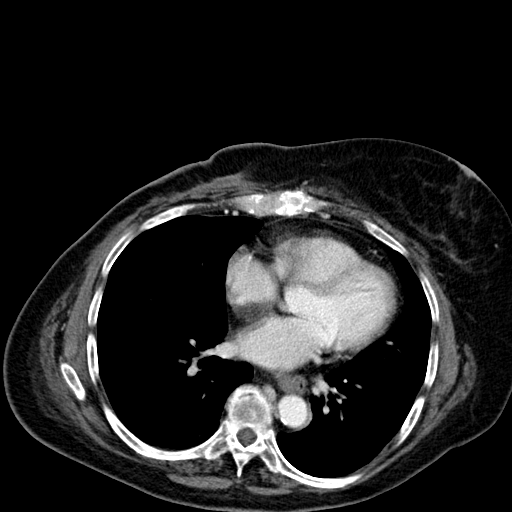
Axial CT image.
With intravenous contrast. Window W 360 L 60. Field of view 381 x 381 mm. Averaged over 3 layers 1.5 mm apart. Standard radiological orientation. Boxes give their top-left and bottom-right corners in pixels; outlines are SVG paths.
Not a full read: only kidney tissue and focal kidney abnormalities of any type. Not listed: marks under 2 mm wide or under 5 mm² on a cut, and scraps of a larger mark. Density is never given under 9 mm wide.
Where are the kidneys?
No kidney is on this slice, which lies roughly 8 cm above the level of the kidneys.
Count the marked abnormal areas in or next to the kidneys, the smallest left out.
None.